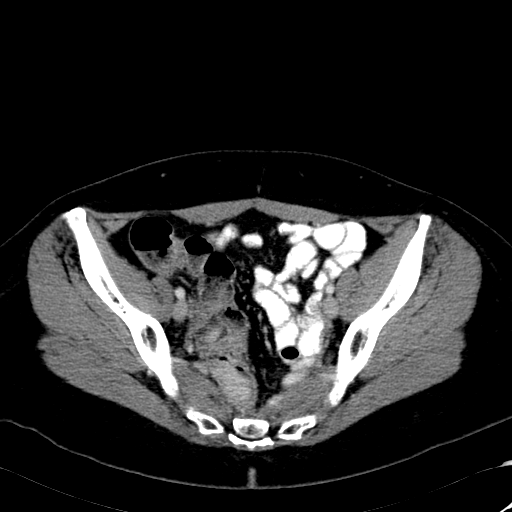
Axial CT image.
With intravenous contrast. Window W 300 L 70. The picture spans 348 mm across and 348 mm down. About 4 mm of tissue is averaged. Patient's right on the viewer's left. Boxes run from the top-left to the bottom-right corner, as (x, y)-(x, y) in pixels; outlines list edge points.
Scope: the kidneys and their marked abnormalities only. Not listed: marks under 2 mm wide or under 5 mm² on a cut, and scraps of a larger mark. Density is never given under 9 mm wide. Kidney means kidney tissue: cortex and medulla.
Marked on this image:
The slice lies below the level of the kidneys, by roughly 7 cm; no kidney tissue is cut.